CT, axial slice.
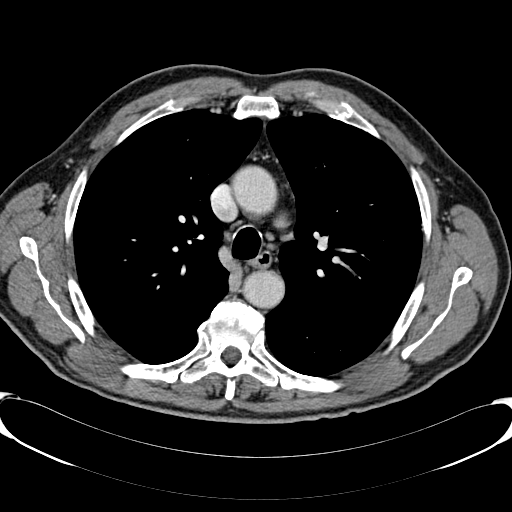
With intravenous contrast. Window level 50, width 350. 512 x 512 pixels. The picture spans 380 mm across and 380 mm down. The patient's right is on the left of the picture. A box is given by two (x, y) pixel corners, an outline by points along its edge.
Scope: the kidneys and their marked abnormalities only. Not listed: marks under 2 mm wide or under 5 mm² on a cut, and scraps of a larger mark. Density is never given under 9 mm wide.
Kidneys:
The slice lies above the level of the kidneys, by roughly 18 cm; no kidney tissue is cut.